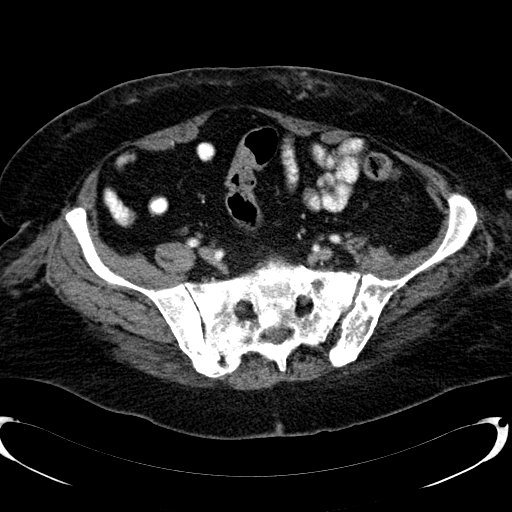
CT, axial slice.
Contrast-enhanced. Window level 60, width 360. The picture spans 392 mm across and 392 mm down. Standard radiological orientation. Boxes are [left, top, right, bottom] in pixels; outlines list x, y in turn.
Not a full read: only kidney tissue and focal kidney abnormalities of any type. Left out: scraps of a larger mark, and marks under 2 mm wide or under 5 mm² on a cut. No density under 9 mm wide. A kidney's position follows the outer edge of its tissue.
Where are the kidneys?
The slice lies below the level of the kidneys, by roughly 9 cm; no kidney tissue is cut.
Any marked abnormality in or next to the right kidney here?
No.
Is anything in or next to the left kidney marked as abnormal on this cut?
No.